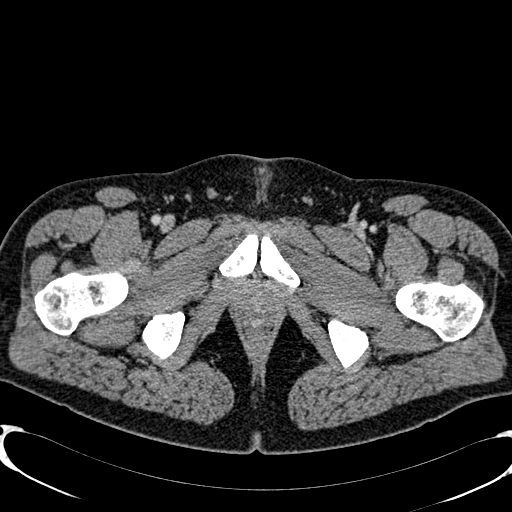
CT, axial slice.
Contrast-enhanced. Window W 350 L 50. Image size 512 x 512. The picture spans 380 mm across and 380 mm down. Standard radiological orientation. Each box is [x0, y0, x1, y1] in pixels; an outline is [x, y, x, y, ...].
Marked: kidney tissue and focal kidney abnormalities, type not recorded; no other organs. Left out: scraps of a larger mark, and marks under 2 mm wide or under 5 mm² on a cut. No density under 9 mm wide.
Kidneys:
This slice is roughly 25 cm below the level of the kidneys and shows no kidney.